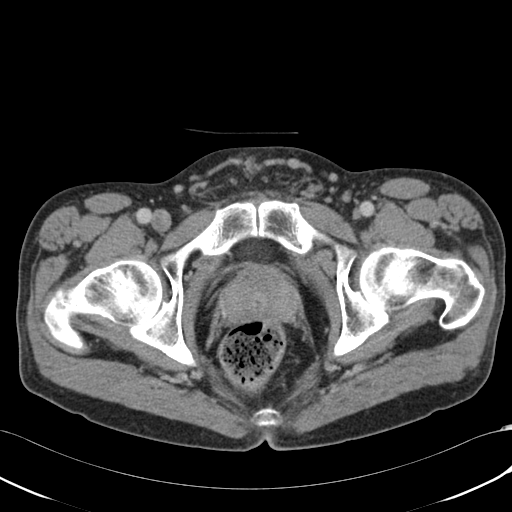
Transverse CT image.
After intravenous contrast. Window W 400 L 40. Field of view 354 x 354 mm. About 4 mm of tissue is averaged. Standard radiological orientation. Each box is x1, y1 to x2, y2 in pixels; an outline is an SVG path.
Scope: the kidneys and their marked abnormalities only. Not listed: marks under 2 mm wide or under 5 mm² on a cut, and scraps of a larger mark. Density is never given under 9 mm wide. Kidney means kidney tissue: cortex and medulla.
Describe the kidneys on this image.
This slice is about 18 cm below the level of the kidneys and shows no kidney.